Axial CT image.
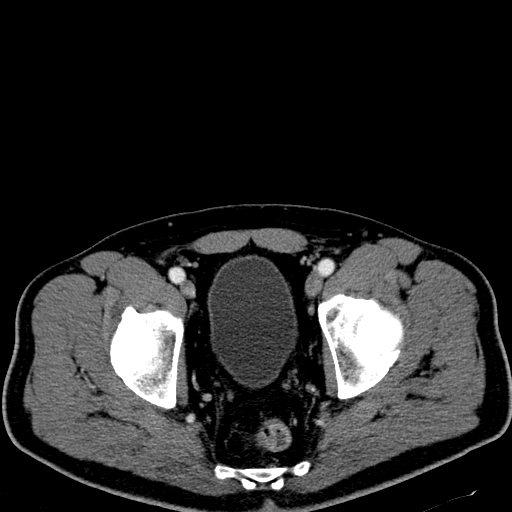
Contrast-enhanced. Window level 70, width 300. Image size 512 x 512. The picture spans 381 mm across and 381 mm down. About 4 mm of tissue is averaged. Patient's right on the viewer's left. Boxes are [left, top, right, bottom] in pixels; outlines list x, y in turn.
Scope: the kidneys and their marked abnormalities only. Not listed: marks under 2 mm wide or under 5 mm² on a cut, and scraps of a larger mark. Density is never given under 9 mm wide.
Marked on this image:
The slice lies below the level of the kidneys, by about 17 cm; no kidney tissue is cut.